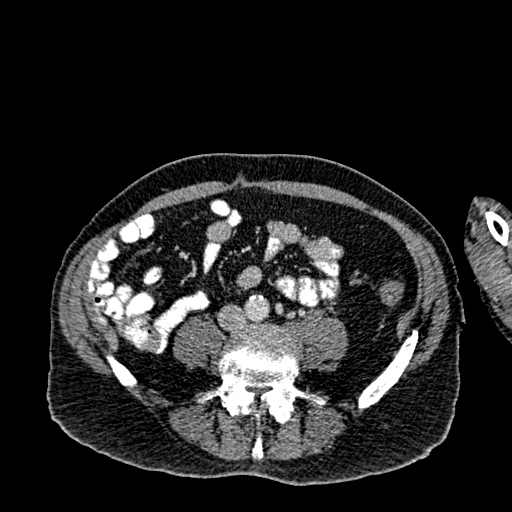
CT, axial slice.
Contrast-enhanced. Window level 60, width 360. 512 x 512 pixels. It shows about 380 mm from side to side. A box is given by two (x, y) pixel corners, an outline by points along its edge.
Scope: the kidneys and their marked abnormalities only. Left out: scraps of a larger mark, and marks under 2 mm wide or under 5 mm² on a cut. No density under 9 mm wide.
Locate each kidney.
No kidney is on this slice, which lies less than 3 cm below the level of the kidney.
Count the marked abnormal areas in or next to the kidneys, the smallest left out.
None.